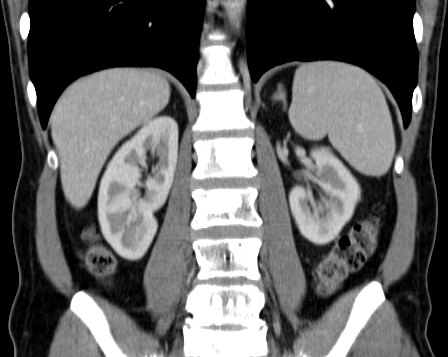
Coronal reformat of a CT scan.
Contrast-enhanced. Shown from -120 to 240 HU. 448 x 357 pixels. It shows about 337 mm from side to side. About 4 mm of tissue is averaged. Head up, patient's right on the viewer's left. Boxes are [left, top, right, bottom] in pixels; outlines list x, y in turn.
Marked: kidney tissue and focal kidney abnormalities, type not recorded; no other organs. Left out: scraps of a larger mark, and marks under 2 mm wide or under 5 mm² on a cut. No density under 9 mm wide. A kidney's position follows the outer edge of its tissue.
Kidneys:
Right kidney [95, 114, 181, 263]. Left kidney tissue: [287, 147, 362, 247].
No lesion is recorded in either kidney on this cut.